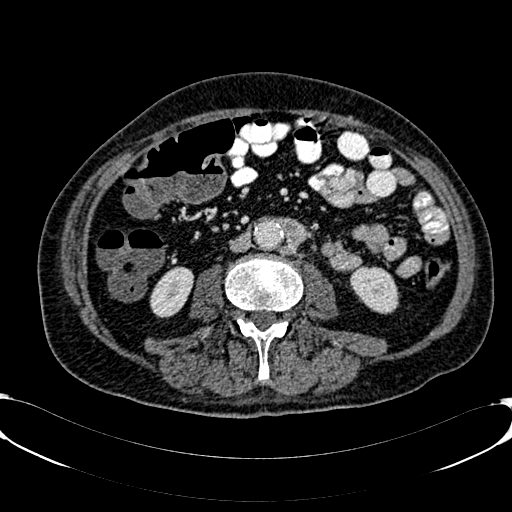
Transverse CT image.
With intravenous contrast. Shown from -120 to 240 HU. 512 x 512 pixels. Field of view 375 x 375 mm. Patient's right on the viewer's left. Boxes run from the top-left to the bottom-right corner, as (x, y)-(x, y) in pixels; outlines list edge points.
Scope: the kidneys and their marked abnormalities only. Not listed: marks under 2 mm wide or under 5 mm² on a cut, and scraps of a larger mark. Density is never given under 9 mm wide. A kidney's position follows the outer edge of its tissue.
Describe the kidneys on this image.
The right renal parenchyma is at (149, 266)-(195, 319), cut through its lower third. Left kidney tissue: (349, 265)-(401, 316); the slice crosses its lower third.
No focal lesion is recorded in either kidney on this cut.